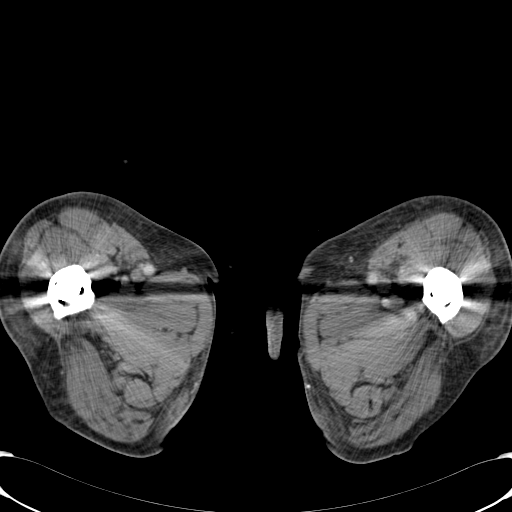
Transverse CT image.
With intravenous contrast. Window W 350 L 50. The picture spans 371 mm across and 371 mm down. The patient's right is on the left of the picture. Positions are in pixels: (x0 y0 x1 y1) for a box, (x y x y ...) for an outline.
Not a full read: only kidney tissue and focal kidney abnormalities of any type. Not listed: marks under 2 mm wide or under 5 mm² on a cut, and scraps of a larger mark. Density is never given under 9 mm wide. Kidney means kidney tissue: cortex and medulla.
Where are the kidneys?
This slice is about 25 cm below the level of the kidneys and shows no kidney.
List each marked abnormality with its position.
None.